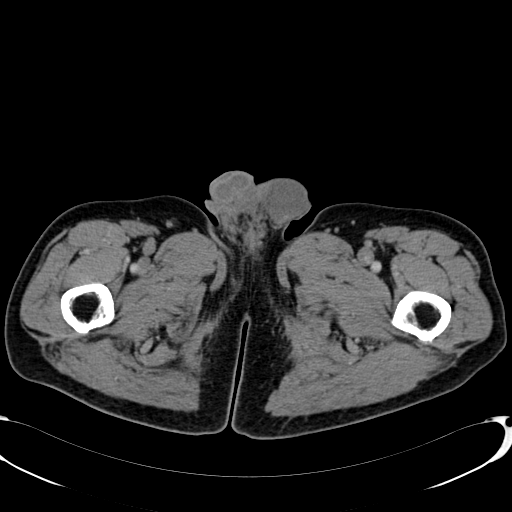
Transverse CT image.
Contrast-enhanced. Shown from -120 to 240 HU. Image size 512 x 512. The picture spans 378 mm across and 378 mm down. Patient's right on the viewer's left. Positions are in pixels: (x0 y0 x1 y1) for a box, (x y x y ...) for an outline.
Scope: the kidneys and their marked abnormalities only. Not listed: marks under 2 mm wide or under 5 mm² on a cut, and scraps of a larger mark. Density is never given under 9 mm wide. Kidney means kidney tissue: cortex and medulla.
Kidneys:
No kidney is on this slice, which lies about 23 cm below the level of the kidneys.